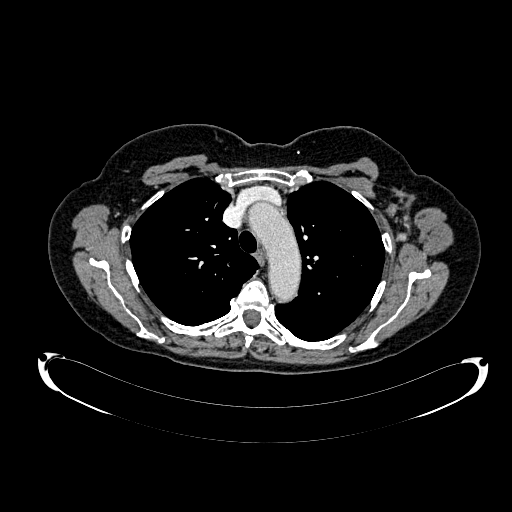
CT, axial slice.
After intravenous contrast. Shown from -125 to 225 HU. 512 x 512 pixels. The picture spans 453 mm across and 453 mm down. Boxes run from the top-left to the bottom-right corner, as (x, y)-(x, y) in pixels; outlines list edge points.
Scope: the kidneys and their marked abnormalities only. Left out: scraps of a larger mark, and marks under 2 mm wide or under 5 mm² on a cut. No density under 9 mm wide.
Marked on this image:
No kidney is on this slice, which lies about 20 cm above the level of the kidneys.